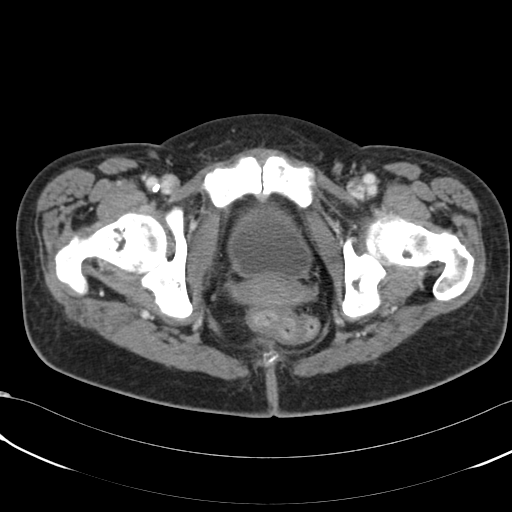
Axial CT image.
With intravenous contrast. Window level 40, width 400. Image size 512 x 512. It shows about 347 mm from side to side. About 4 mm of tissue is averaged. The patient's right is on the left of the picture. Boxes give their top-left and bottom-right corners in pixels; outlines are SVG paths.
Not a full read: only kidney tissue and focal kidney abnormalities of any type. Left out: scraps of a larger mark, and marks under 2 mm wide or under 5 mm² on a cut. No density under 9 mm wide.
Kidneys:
The slice lies below the level of the kidneys, by roughly 16 cm; no kidney tissue is cut.